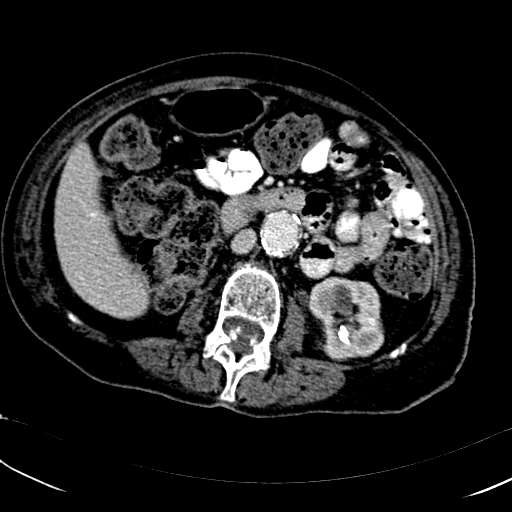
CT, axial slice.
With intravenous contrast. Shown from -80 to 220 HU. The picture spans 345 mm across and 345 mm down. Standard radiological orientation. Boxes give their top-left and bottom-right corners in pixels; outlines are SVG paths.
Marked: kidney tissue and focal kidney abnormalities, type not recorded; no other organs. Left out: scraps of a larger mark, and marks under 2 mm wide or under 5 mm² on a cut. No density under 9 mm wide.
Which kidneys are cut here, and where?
There is no right kidney. Left kidney x1=308 y1=275 x2=385 y2=362, cut through its lower pole.
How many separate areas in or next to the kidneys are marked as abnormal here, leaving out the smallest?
One.
- 18 x 12 mm abnormality of the left kidney, anterior part, at x1=332 y1=284 x2=352 y2=312; attenuation near 20 HU, darker than the nearby kidney tissue (about 110 HU).